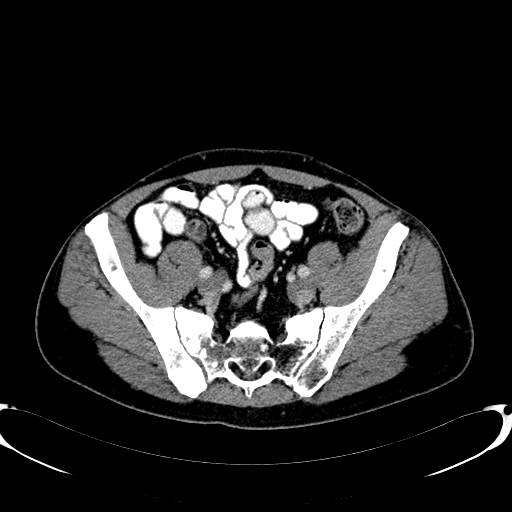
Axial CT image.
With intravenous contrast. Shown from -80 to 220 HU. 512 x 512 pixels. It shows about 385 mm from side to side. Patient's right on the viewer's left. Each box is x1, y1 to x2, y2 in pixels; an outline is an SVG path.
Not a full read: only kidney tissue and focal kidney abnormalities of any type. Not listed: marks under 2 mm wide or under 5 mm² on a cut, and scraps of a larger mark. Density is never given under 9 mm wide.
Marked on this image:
No kidney is on this slice, which lies roughly 8 cm below the level of the kidneys.